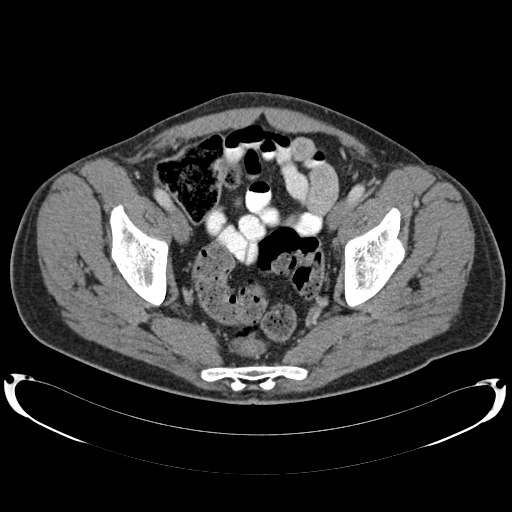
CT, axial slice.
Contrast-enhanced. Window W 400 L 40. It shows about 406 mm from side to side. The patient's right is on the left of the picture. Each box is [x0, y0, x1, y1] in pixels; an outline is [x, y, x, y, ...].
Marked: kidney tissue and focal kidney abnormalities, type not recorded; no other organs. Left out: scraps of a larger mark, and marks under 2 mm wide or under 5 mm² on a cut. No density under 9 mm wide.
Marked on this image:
The slice lies below the level of the kidneys, by roughly 14 cm; no kidney tissue is cut.